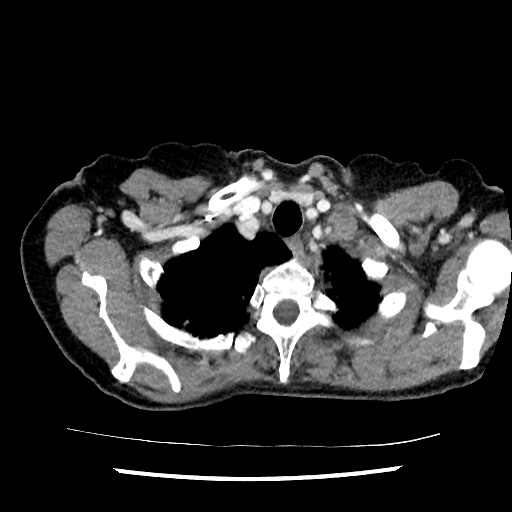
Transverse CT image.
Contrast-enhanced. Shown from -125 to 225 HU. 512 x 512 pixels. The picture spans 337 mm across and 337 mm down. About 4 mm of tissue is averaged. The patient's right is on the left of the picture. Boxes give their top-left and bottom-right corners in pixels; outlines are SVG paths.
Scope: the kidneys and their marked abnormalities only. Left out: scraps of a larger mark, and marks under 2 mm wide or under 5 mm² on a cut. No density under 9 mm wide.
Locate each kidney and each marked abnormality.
No kidney is on this slice, which lies roughly 25 cm above the level of the kidneys.